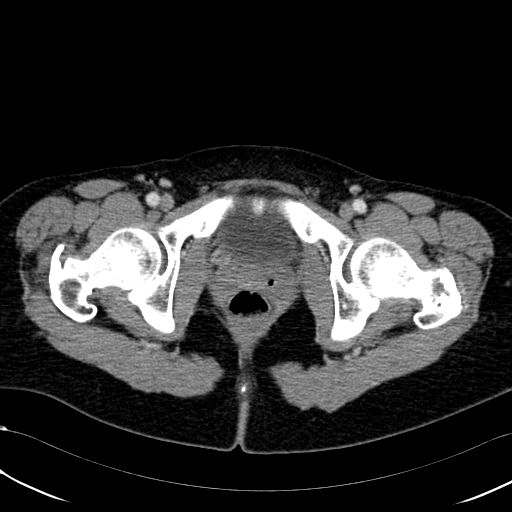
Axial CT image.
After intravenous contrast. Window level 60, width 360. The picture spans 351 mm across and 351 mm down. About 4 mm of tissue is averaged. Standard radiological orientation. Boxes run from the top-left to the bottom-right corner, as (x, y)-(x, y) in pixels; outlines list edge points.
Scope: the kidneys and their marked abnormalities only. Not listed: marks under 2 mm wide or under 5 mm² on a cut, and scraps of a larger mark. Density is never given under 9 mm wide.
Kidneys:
The slice lies below the level of the kidneys, by about 19 cm; no kidney tissue is cut.